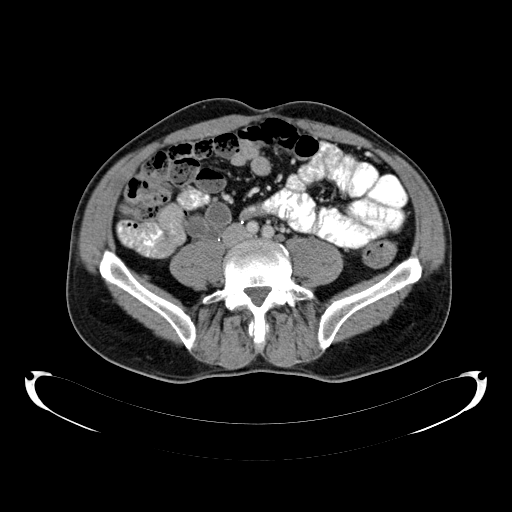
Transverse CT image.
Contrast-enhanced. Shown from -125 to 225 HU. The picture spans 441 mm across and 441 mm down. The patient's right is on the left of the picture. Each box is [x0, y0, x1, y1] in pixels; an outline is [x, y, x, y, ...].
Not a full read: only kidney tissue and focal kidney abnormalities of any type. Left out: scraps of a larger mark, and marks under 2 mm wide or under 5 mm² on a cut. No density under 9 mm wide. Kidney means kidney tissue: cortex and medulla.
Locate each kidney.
This slice is less than 3 cm below the level of the kidneys and shows no kidney.
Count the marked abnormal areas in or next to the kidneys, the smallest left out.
None.